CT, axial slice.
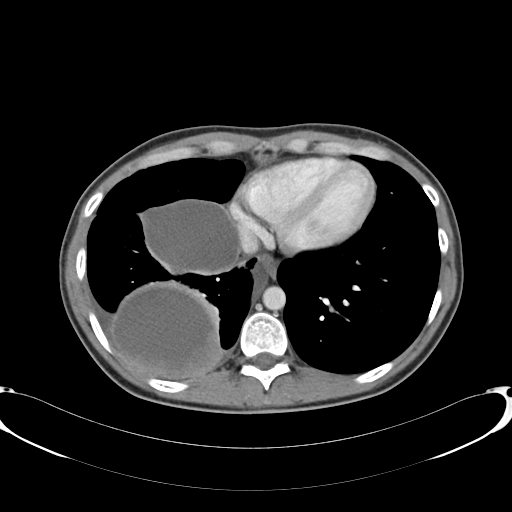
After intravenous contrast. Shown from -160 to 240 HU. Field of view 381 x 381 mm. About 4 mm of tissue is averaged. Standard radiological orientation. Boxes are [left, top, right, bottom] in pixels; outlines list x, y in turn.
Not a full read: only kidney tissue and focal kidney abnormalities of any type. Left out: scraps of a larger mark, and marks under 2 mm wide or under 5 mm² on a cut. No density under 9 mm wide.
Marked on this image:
No kidney is on this slice, which lies about 6 cm above the level of the kidneys.